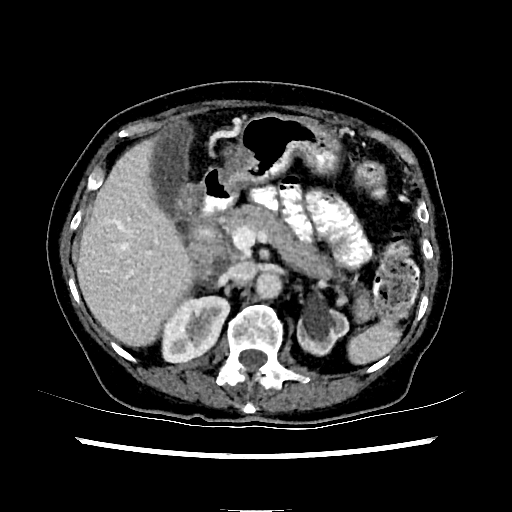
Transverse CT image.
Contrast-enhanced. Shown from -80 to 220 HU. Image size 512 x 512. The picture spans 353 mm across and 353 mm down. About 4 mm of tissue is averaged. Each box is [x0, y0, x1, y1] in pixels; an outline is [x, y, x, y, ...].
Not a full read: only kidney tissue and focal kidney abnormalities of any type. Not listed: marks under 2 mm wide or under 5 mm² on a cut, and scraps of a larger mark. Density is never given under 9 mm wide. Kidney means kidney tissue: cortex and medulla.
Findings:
Right kidney tissue: outline [210, 296, 223, 298, 230, 306, 229, 313, 225, 319, 225, 324, 221, 329, 221, 332, 216, 343, 203, 355, 191, 358, 191, 360, 179, 363, 168, 362, 163, 356, 163, 348, 166, 329, 174, 313, 188, 300, 194, 301, 196, 299], at the level of its upper pole. Left kidney tissue: outline [329, 310, 335, 310, 340, 312, 349, 322, 349, 328, 347, 333, 344, 336, 338, 338, 335, 343, 326, 352, 328, 354, 315, 355, 305, 350, 301, 346, 299, 341, 298, 343, 297, 337, 298, 323, 300, 320, 301, 323, 304, 319, 306, 333, 313, 341, 321, 341, 325, 338, 331, 329, 331, 325, 328, 318, 328, 314, 330, 312].
No focal abnormality is marked in either kidney on this image.